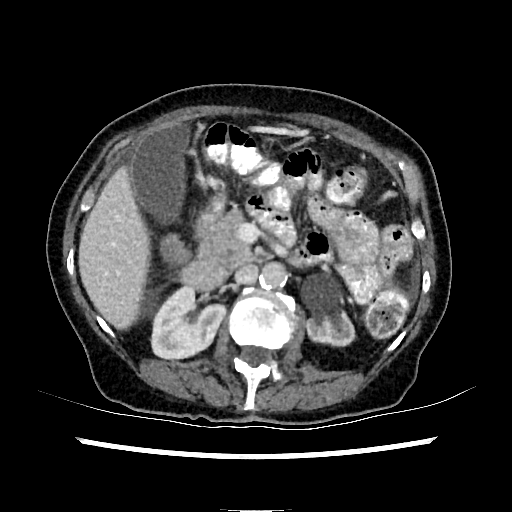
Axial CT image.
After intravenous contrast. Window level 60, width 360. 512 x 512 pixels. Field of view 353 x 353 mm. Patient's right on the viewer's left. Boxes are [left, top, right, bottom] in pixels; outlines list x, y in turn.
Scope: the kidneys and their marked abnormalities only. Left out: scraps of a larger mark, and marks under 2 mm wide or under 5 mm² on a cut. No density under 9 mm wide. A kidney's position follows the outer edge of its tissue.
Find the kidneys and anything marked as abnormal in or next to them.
The right renal parenchyma is at [150, 284, 228, 361]. Left kidney tissue: [306, 308, 356, 348], cut through its middle third.
No focal abnormality is marked in either kidney on this image.